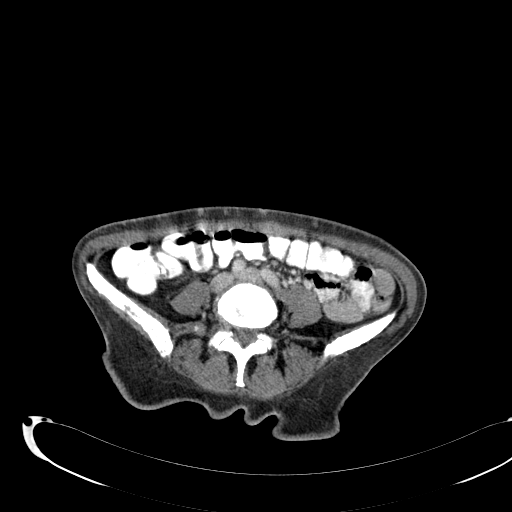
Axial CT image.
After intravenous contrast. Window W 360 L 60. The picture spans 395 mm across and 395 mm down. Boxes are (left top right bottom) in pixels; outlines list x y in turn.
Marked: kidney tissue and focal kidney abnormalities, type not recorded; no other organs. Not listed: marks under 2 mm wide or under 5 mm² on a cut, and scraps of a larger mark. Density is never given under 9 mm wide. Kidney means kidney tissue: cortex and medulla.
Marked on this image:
No right kidney tissue is outlined on this cut, only the abnormality. No left kidney on this image.
Abnormality of the right kidney, 1.0 x 0.3 cm, at (179 276 195 282).